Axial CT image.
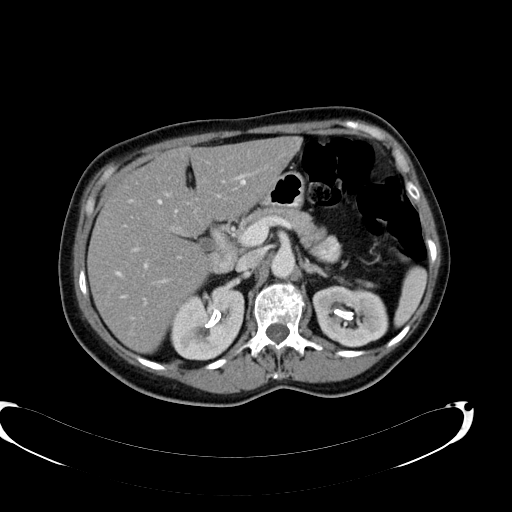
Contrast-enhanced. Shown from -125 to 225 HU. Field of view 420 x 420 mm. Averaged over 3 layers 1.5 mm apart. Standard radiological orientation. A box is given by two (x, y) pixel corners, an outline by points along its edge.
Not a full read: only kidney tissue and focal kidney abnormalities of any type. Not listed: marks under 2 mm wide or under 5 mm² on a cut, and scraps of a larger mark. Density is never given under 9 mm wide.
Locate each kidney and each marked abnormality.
Right kidney (171, 286)-(246, 362). The left renal parenchyma is at (311, 284)-(390, 349).
No focal lesion is recorded in either kidney on this cut.